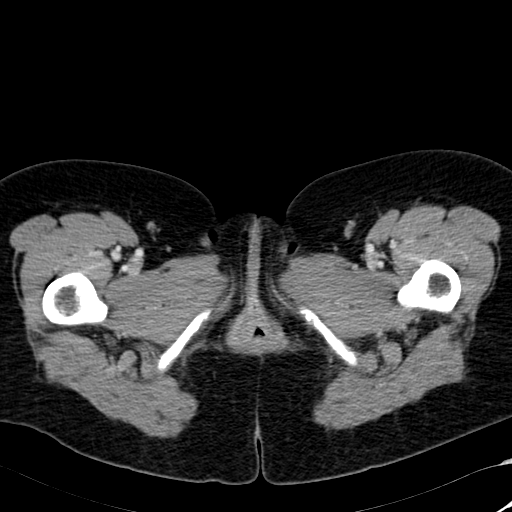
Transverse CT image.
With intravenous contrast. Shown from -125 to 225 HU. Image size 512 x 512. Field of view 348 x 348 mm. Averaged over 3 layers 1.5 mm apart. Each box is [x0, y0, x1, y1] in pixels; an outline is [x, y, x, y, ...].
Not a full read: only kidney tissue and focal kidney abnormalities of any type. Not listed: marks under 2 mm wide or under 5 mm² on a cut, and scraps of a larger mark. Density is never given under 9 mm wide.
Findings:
This slice is roughly 20 cm below the level of the kidneys and shows no kidney.